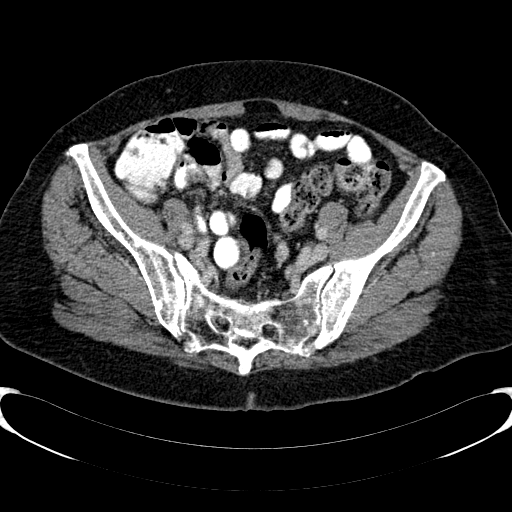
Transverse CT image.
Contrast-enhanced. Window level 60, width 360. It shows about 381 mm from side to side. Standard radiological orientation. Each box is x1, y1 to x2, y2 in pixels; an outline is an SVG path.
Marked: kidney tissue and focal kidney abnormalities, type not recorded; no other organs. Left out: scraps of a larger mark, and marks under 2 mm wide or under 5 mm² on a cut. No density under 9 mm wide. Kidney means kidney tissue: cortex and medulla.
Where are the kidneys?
This slice is roughly 6 cm below the level of the kidneys and shows no kidney.
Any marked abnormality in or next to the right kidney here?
No.
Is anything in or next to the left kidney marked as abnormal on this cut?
No.